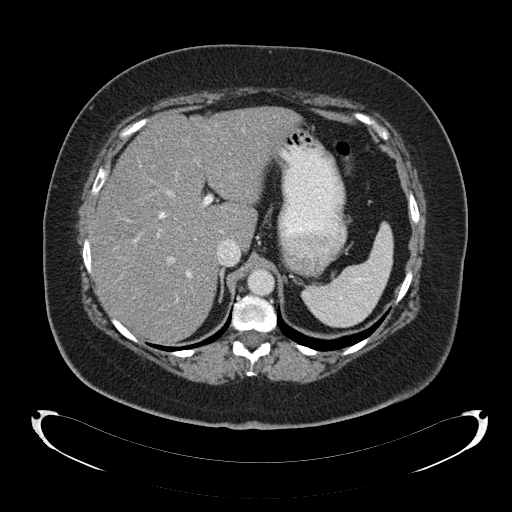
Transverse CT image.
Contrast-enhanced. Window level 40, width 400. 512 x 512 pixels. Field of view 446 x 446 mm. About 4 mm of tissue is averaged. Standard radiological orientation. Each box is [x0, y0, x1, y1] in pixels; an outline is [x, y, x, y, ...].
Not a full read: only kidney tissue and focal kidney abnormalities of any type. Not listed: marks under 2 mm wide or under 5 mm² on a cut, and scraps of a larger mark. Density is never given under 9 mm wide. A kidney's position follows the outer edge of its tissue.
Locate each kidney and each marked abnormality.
The slice lies above the level of the kidneys, by about 3 cm; no kidney tissue is cut.